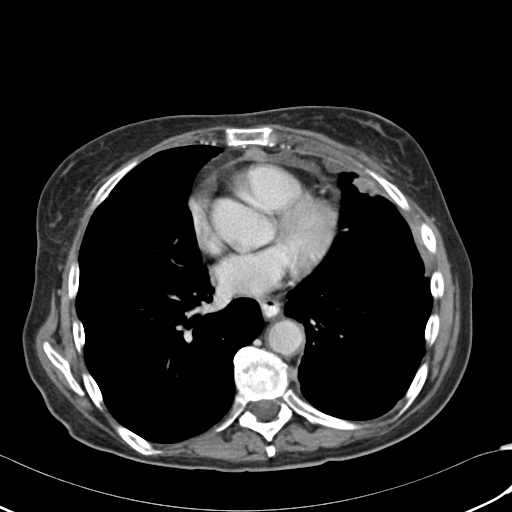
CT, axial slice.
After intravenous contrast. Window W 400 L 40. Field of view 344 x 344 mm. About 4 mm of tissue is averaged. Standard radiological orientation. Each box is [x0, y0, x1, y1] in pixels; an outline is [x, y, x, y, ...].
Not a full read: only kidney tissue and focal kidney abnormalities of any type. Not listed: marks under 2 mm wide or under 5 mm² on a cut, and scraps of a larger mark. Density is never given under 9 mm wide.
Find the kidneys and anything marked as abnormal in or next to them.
No kidney is on this slice, which lies about 9 cm above the level of the kidneys.